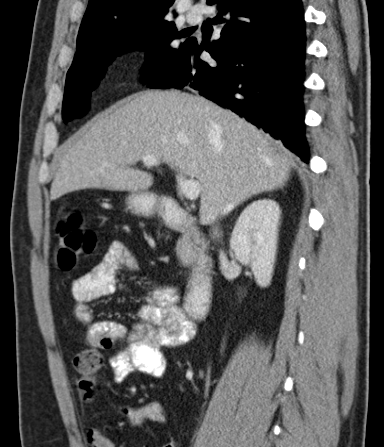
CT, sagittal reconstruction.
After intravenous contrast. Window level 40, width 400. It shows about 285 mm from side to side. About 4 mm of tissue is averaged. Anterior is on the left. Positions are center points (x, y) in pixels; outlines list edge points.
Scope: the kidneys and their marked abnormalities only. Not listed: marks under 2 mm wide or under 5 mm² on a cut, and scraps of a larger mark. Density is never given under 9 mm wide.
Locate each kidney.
Right kidney tissue: outline (263, 198) (270, 199) (278, 206) (280, 211) (280, 220) (277, 231) (276, 254) (274, 259) (272, 275) (270, 281) (267, 284) (259, 284) (255, 280) (251, 266) (235, 258) (235, 250) (232, 248) (230, 239) (237, 220) (244, 210) (255, 201).
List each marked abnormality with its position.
No lesion is recorded in the right kidney on this cut.